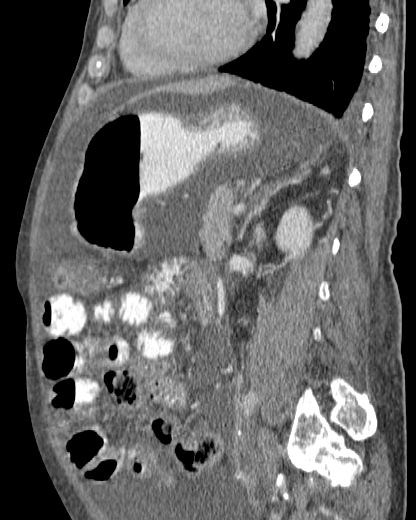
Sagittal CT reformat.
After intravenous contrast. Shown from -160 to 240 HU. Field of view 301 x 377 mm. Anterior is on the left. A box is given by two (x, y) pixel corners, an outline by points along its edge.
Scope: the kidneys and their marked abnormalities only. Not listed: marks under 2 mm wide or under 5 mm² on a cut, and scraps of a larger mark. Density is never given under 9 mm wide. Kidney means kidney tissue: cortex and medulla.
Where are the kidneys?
Left kidney tissue: (275, 207)-(314, 260).
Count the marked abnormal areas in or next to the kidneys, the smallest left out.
None.
No focal abnormality is marked in the left kidney on this image.